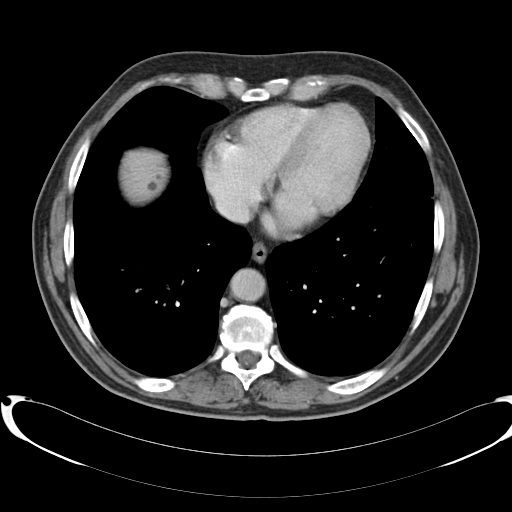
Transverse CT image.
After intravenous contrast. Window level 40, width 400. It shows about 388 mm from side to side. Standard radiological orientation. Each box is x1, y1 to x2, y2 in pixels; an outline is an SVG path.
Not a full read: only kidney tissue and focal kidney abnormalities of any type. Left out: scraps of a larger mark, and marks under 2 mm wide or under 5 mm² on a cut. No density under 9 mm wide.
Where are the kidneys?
No kidney is on this slice, which lies about 10 cm above the level of the kidneys.
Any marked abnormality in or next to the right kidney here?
No.
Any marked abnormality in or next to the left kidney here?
No.